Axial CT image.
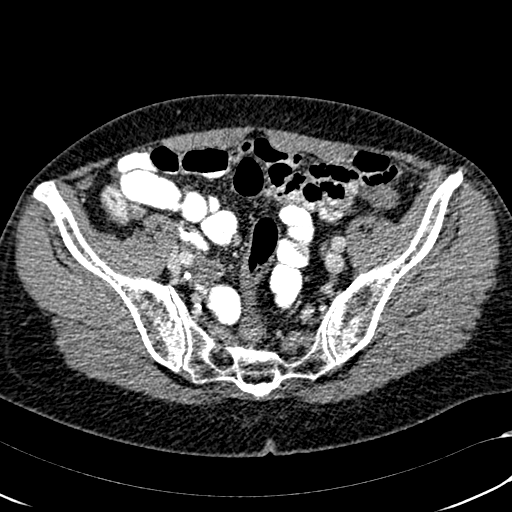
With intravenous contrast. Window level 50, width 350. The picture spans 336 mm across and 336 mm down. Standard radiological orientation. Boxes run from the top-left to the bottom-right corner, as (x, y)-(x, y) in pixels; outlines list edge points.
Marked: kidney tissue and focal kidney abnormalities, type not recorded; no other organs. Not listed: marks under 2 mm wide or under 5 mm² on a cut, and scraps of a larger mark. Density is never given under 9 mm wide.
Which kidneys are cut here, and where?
No kidney is on this slice, which lies about 9 cm below the level of the kidneys.
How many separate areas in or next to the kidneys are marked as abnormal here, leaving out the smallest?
None.